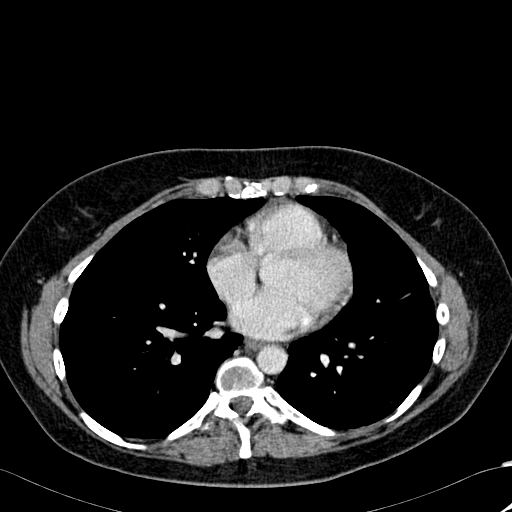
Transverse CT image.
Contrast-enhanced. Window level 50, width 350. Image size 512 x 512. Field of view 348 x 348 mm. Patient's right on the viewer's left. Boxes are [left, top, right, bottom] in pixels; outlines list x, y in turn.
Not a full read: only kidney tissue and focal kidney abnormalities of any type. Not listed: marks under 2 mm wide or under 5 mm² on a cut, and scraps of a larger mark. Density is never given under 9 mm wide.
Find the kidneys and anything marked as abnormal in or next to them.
No kidney is on this slice, which lies roughly 9 cm above the level of the kidneys.